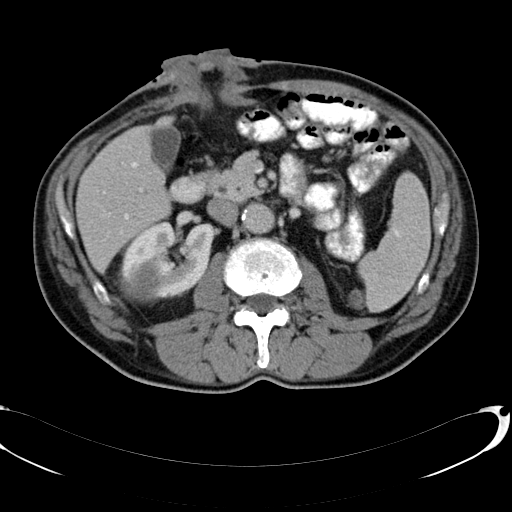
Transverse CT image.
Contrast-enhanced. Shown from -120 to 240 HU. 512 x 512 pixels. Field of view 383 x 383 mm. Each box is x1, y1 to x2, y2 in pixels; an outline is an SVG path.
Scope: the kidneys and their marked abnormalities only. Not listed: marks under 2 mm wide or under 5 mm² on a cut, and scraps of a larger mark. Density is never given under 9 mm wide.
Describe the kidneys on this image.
Right kidney tissue: outline M164 222L170 223L171 228L174 231L175 242L174 245L168 248L167 257L168 260L175 263L176 266H178L186 258L182 254V246L186 241L188 234L194 227L199 225H205L206 223H209L213 226L215 234L213 243L211 244L209 262L207 263L205 273L203 274L201 279L193 287H191L188 290H185L183 293L173 295L172 297H165L158 299L157 297L159 296L155 295V291L159 284V278L157 273L150 266H148L138 271L130 279H124V275L122 272L124 258L126 257L128 247L131 245V243L144 231L158 225L159 223Z. The left kidney is not seen on this cut.
[{"finding": "focal abnormality", "kidney": "right", "site": "posterolateral part", "size": "29 by 24 mm", "density": "mean about 45 HU, lower than the kidney tissue beside it (about 115 HU)", "location": "x1=120 y1=265 x2=160 y2=302"}]